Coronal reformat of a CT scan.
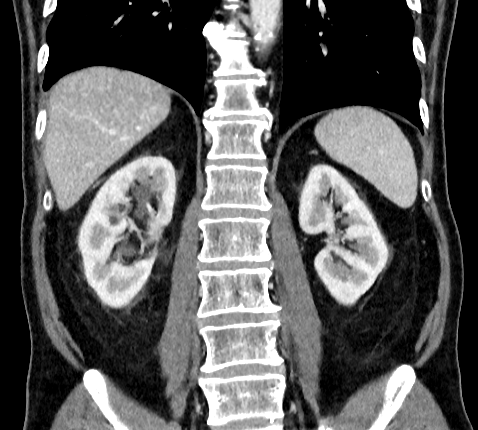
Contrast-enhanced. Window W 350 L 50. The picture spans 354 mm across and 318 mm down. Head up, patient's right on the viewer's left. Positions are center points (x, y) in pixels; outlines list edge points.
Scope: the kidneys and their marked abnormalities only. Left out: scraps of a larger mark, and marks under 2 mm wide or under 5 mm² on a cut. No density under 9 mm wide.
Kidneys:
Right kidney tissue: outline (145, 155) (164, 157) (168, 159) (173, 165) (176, 171) (176, 200) (174, 203) (170, 222) (156, 234) (153, 234) (152, 230) (154, 219) (158, 211) (159, 205) (158, 197) (149, 190) (148, 186) (144, 181) (136, 180) (130, 187) (126, 194) (125, 202) (121, 206) (121, 210) (126, 213) (127, 217) (126, 228) (119, 235) (116, 243) (112, 247) (107, 262) (109, 265) (115, 262) (120, 262) (124, 266) (128, 267) (132, 266) (142, 259) (148, 259) (152, 257) (153, 262) (146, 283) (131, 303) (124, 308) (113, 308) (103, 303) (85, 276) (83, 257) (79, 248) (78, 240) (80, 229) (91, 207) (93, 200) (108, 179) (119, 169) (133, 160). Left kidney tissue: outline (316, 164) (330, 165) (337, 170) (353, 186) (357, 195) (368, 207) (388, 246) (388, 261) (383, 271) (374, 280) (372, 286) (352, 305) (341, 304) (334, 298) (323, 284) (315, 268) (315, 257) (328, 244) (330, 237) (324, 232) (317, 235) (307, 234) (300, 224) (300, 200) (303, 187) (306, 183) (311, 168).
[{"finding": "focal lesion", "kidney": "right", "site": "interpolar region", "size": "10 by 8 mm", "location": "center (115, 221)"}]
No focal abnormality is marked in the left kidney on this image.